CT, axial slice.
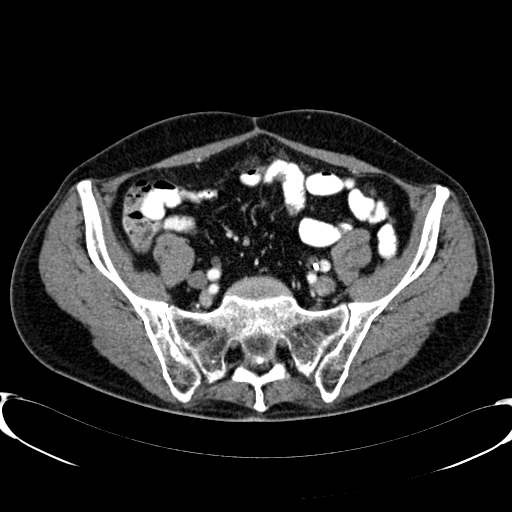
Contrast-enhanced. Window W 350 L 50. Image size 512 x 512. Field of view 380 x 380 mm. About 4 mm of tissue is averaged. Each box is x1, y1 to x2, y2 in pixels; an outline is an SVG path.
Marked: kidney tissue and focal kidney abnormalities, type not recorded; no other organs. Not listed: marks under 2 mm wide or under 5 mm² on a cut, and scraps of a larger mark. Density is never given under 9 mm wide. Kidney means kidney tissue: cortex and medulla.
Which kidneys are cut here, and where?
This slice is about 10 cm below the level of the kidneys and shows no kidney.
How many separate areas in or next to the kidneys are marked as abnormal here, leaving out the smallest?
None.